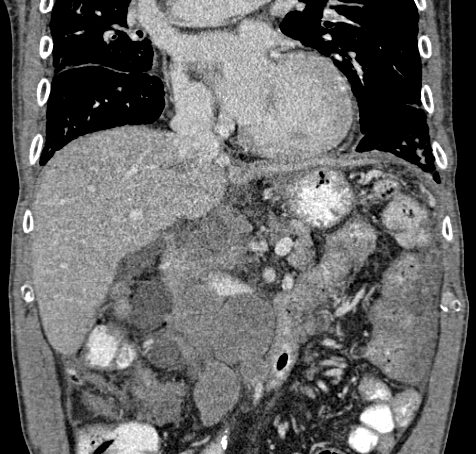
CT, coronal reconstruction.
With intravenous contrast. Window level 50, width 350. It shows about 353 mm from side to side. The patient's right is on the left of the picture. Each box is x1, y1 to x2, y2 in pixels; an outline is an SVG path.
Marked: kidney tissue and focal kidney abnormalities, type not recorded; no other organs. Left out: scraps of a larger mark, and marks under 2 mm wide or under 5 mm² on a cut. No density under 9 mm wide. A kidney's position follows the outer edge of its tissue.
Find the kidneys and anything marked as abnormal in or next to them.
The right renal parenchyma is at x1=110 y1=283 x2=131 y2=317. The left kidney is not seen on this cut.
The right kidney shows no marked focal lesion here.